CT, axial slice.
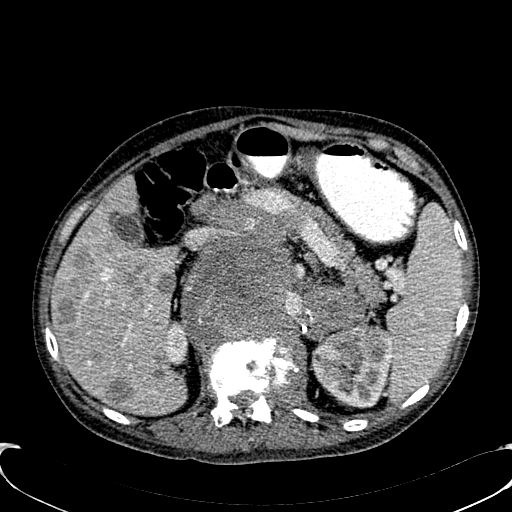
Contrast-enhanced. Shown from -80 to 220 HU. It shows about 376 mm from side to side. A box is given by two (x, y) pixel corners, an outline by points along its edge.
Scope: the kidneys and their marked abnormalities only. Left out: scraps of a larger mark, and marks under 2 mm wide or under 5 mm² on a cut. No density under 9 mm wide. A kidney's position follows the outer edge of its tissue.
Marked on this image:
The right renal parenchyma is at (165, 322)-(188, 364); the slice crosses its upper pole. Left kidney (311, 326)-(393, 410), at the level of its upper pole.
Left renal focal abnormality, at (315, 354)-(321, 362); under 5 mm on this cut.
No focal abnormality is recorded in the right kidney on this cut.